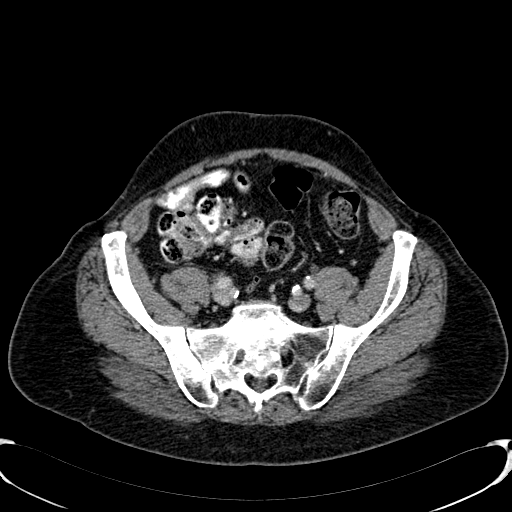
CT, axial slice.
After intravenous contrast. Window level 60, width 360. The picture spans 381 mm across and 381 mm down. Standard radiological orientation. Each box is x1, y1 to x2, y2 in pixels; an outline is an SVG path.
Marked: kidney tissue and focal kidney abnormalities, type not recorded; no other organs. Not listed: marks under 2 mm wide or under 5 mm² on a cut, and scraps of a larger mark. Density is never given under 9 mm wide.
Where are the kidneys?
This slice is roughly 9 cm below the level of the kidneys and shows no kidney.
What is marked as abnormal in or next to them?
None.